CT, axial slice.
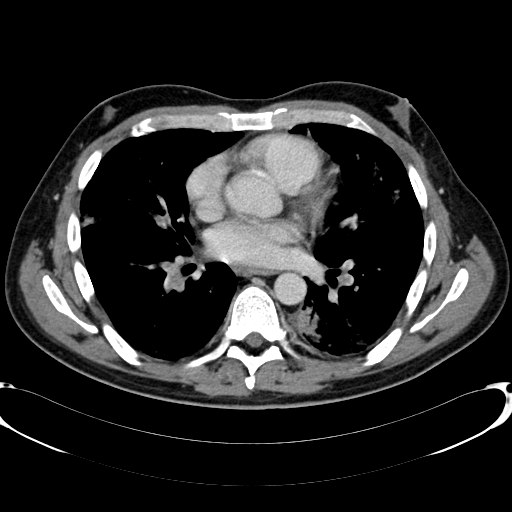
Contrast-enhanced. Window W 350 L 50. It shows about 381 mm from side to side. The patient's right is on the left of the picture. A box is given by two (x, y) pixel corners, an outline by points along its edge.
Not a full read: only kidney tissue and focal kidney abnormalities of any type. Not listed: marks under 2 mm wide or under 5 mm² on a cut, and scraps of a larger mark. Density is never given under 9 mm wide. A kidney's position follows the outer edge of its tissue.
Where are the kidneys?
The slice lies above the level of the kidneys, by about 11 cm; no kidney tissue is cut.
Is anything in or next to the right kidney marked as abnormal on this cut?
No.
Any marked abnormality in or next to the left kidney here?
No.